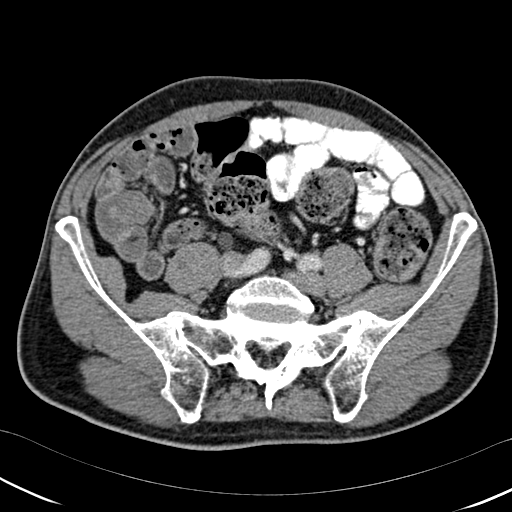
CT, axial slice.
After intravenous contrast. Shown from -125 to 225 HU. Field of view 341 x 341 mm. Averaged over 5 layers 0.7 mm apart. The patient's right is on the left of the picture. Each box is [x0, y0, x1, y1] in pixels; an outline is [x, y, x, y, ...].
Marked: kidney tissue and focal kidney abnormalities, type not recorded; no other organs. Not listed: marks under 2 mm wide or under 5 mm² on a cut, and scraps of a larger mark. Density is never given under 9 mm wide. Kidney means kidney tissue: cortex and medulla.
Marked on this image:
The slice lies below the level of the kidneys, by roughly 8 cm; no kidney tissue is cut.